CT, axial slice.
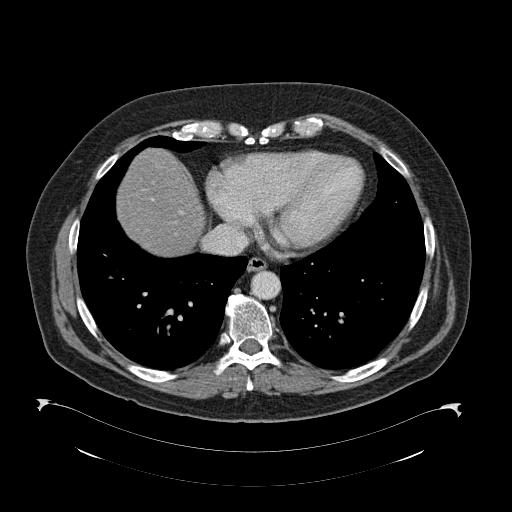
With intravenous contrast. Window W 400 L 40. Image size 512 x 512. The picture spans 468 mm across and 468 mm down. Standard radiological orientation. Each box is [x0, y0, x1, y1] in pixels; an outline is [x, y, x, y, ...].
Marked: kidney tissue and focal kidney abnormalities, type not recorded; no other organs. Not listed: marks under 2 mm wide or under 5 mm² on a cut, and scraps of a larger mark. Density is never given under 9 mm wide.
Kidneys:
This slice is roughly 8 cm above the level of the kidneys and shows no kidney.